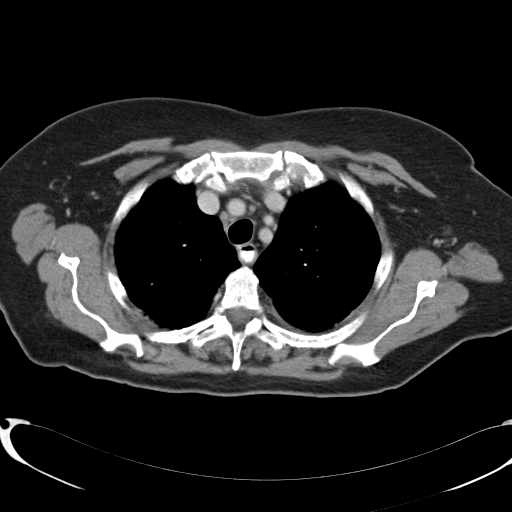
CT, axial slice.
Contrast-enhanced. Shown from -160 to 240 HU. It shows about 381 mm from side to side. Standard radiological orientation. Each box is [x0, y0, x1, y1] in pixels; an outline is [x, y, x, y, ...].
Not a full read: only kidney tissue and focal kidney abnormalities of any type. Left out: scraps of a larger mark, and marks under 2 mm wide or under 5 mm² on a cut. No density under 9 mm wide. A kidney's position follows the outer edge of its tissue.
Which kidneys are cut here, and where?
The slice lies above the level of the kidneys, by about 21 cm; no kidney tissue is cut.
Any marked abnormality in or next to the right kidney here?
No.
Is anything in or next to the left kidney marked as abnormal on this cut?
No.